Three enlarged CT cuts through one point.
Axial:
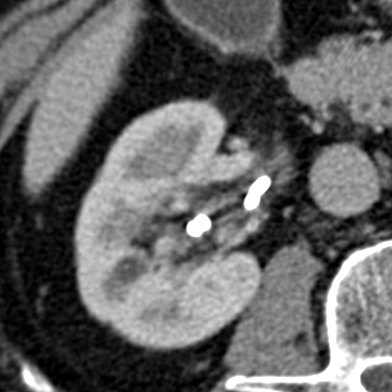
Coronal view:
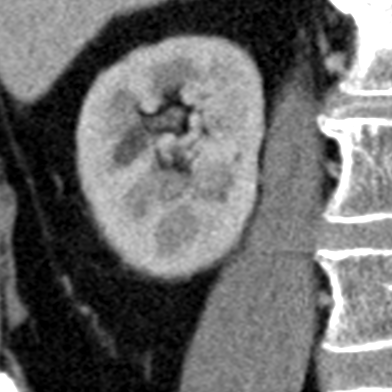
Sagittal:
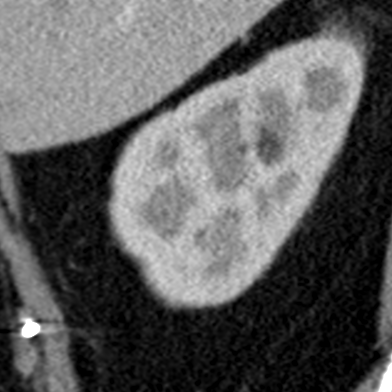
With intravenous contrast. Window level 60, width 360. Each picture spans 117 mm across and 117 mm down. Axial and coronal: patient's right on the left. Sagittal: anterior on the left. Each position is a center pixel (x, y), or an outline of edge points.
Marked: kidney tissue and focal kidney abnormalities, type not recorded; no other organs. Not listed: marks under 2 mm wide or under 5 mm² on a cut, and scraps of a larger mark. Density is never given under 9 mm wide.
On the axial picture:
Right kidney tissue: outline (181, 102) (209, 103) (217, 107) (227, 117) (225, 134) (221, 136) (218, 150) (213, 154) (213, 157) (203, 163) (198, 170) (186, 174) (174, 186) (168, 197) (163, 200) (159, 210) (143, 225) (141, 234) (133, 241) (134, 247) (140, 251) (139, 255) (125, 256) (116, 266) (116, 274) (120, 279) (133, 280) (139, 277) (147, 268) (147, 260) (151, 259) (159, 267) (169, 268) (173, 275) (179, 276) (194, 266) (201, 265) (204, 260) (214, 255) (247, 255) (256, 260) (259, 271) (258, 288) (255, 296) (236, 317) (230, 318) (217, 332) (202, 338) (200, 342) (178, 347) (151, 347) (133, 343) (128, 337) (116, 332) (109, 323) (105, 323) (101, 318) (93, 315) (86, 306) (76, 277) (76, 221) (83, 207) (86, 193) (93, 187) (95, 180) (100, 176) (107, 155) (126, 127) (138, 117) (158, 111) (163, 106), at the level of its middle third.
10 mm lesion of the right kidney, posterolateral part, at center (131, 267).
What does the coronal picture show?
Right kidney tissue: outline (181, 35) (220, 37) (247, 52) (256, 67) (262, 85) (264, 94) (264, 124) (257, 151) (255, 194) (237, 238) (228, 252) (217, 261) (190, 275) (166, 278) (151, 275) (136, 268) (105, 237) (94, 216) (84, 189) (76, 157) (76, 133) (84, 101) (96, 79) (106, 69) (134, 50) (160, 42) (171, 36).
Lesion of the right kidney, lateral part, 11 mm, at center (130, 148).
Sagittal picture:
Right kidney tissue: outline (328, 27) (334, 27) (343, 33) (351, 35) (362, 49) (363, 80) (362, 88) (357, 98) (357, 106) (347, 126) (344, 142) (335, 155) (332, 164) (325, 172) (311, 206) (280, 246) (265, 270) (238, 296) (204, 307) (185, 307) (167, 302) (147, 280) (140, 263) (125, 251) (114, 231) (111, 219) (113, 187) (116, 170) (126, 146) (134, 134) (145, 124) (177, 106) (207, 85) (226, 77) (242, 74) (269, 52) (313, 36).
The right kidney has a lesion of 9 mm, posterior part, at center (268, 149).
Axial center (131, 267), coronal center (130, 148) and sagittal center (268, 149) show the same lesion: right kidney, posterolateral part, at the junction of the middle third and upper third, 10 x 8 x 9 mm (transverse x AP x craniocaudal).